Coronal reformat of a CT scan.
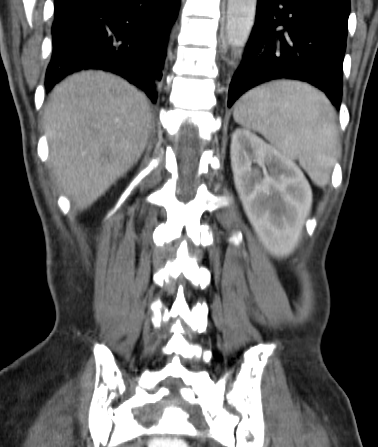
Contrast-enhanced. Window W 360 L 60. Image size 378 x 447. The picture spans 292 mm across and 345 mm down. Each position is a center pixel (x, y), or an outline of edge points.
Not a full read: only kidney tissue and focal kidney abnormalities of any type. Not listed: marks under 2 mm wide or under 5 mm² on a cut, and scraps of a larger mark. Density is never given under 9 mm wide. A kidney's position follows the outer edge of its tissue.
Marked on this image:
No right kidney on this image. Left kidney tissue: outline (244, 127) (256, 134) (295, 163) (306, 177) (308, 185) (311, 189) (312, 204) (304, 225) (304, 230) (293, 251) (283, 257) (273, 255) (265, 247) (261, 238) (256, 233) (256, 229) (250, 221) (239, 196) (230, 159) (230, 149) (231, 138) (234, 131).